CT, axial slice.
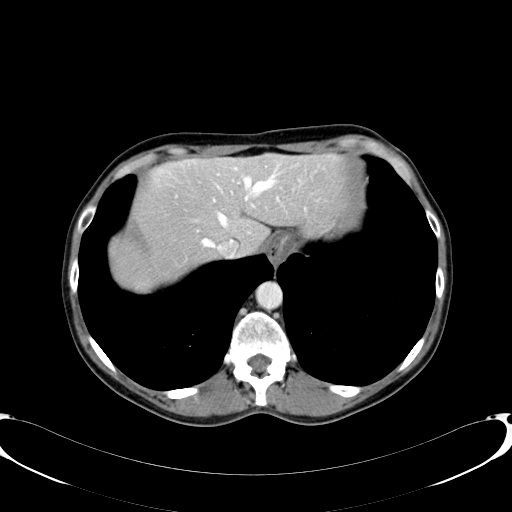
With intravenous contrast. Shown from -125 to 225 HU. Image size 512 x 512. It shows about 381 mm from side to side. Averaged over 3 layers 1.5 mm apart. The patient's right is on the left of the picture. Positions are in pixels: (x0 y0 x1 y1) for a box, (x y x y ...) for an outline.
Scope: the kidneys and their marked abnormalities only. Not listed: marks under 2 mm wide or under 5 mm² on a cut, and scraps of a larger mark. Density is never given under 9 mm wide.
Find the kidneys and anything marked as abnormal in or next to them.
No kidney is on this slice, which lies about 3 cm above the level of the kidneys.